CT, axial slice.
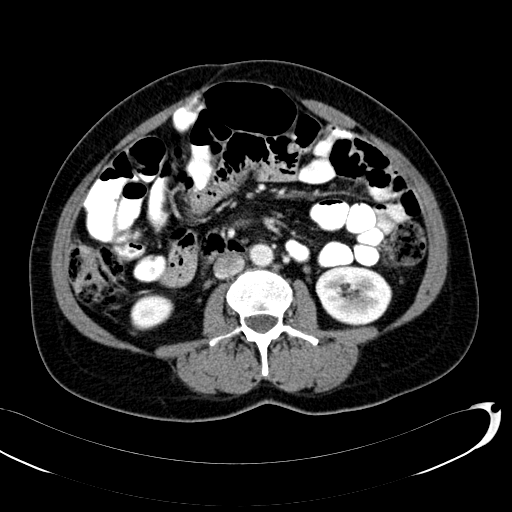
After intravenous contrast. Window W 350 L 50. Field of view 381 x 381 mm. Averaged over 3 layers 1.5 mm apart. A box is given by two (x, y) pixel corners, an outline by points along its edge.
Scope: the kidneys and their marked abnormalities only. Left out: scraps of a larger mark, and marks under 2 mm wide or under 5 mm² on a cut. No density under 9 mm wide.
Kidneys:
Right kidney tissue: (130, 294)-(174, 330); the slice crosses its lower third. Left kidney tissue: (314, 264)-(393, 327), at the level of its lower third.
No focal lesion is recorded in either kidney on this cut.